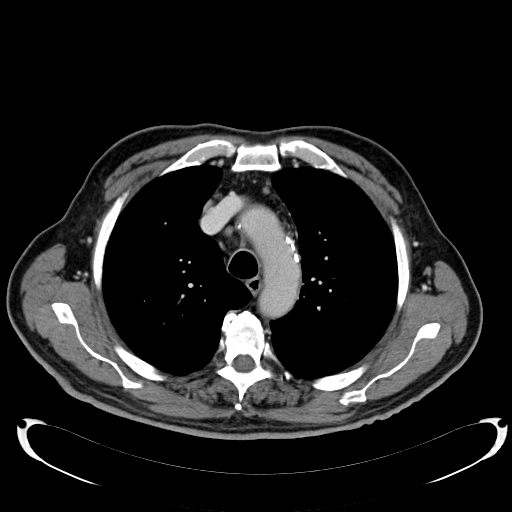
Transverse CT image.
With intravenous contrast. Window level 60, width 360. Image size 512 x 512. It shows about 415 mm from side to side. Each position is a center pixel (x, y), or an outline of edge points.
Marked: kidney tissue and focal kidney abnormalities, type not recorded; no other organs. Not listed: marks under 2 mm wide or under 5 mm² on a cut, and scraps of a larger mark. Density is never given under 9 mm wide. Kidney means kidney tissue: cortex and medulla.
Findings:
No kidney is on this slice, which lies about 24 cm above the level of the kidneys.